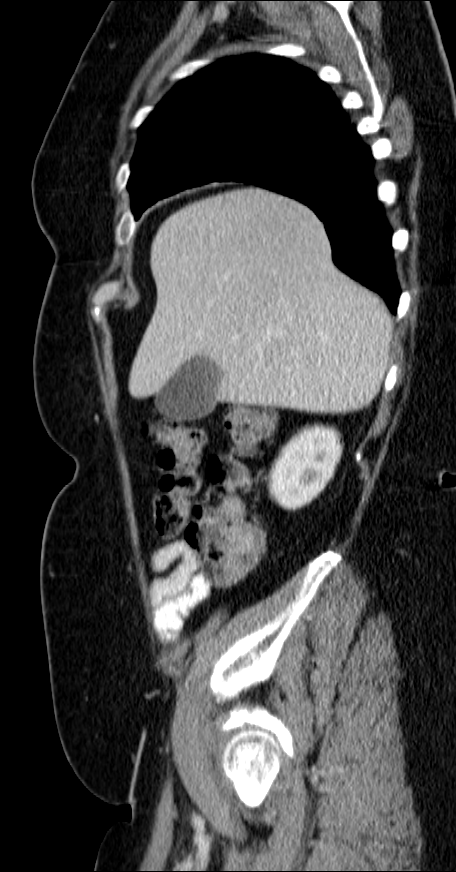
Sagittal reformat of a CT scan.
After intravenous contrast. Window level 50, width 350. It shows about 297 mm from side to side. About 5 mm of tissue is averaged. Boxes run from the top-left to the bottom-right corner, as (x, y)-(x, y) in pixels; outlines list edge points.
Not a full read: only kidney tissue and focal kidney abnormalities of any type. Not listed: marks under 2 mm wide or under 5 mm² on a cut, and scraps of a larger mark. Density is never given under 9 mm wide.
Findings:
Right kidney tissue: outline (314, 426) (332, 428) (336, 431) (341, 445) (341, 456) (331, 478) (324, 489) (313, 500) (305, 505) (294, 510) (289, 510) (281, 506) (271, 494) (271, 473) (283, 448) (289, 441) (301, 431) (306, 428).
The right kidney shows no marked focal abnormality here.